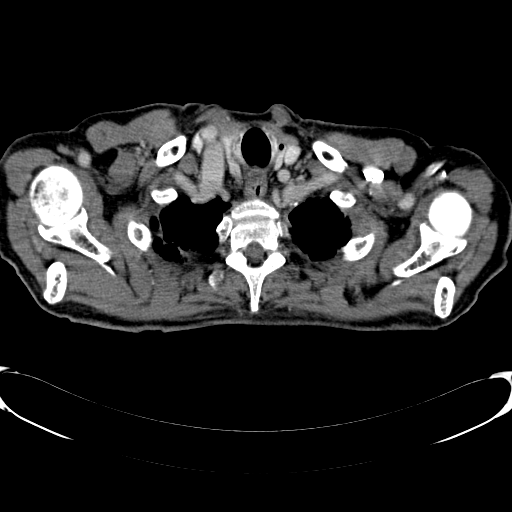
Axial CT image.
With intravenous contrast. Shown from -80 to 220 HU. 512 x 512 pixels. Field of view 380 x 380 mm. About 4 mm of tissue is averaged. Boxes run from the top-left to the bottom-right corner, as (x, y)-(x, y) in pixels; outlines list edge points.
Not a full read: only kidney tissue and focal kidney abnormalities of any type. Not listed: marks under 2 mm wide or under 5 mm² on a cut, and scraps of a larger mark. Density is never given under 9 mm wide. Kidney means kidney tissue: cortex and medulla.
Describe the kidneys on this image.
No kidney is on this slice, which lies roughly 26 cm above the level of the kidneys.